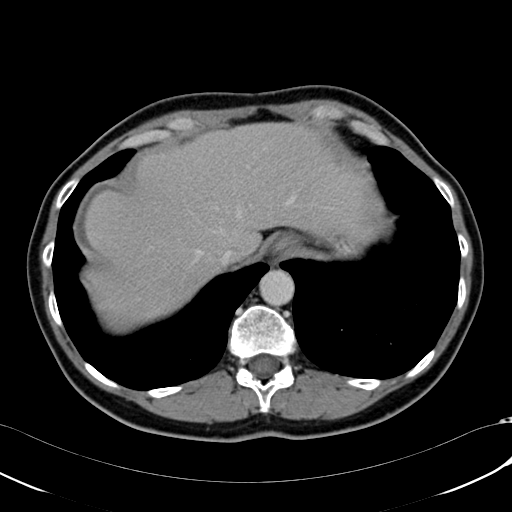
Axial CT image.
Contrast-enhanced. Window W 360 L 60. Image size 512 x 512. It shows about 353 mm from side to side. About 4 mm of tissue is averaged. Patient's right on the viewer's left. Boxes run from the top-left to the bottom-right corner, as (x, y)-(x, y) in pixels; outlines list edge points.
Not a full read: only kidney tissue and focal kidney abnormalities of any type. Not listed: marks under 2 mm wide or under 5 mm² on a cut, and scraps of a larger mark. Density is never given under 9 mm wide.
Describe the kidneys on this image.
No kidney is on this slice, which lies about 3 cm above the level of the kidneys.